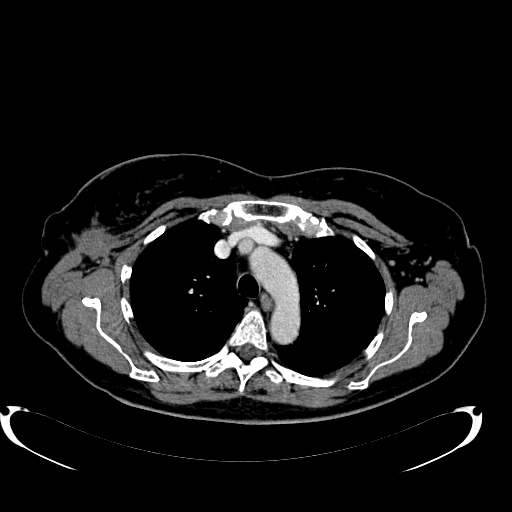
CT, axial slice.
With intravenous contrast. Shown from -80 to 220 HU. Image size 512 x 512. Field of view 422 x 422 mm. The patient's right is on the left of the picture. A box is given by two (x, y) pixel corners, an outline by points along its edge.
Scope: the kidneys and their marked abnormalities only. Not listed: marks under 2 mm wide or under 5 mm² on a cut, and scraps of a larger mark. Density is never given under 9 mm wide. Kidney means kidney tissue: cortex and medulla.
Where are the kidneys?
The slice lies above the level of the kidneys, by about 17 cm; no kidney tissue is cut.
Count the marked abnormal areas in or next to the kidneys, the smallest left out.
None.